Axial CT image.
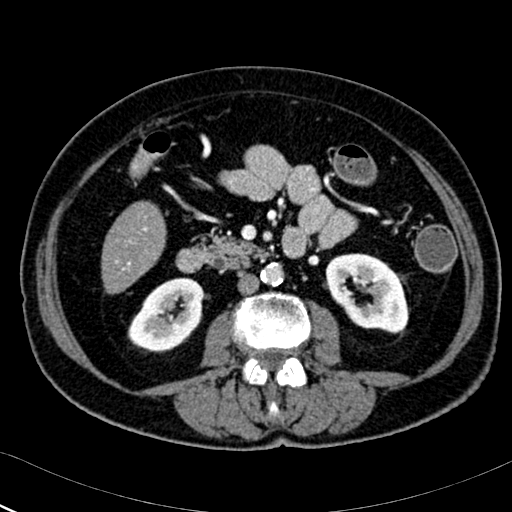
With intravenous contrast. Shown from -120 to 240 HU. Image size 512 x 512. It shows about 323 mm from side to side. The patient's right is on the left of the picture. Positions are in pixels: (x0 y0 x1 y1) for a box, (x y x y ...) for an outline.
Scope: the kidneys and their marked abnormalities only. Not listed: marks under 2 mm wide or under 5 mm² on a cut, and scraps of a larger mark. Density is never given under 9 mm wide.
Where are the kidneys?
Right kidney tissue: outline (177 278 192 279 204 291 204 299 201 300 202 314 199 324 178 344 169 349 148 349 134 342 130 337 130 328 134 319 143 309 146 299 165 281 170 281). Left kidney tissue: outline (350 254 363 254 371 256 368 258 385 264 398 277 404 298 406 300 406 307 408 310 408 321 402 329 396 332 391 332 382 328 364 329 351 318 347 308 342 302 340 302 334 296 332 290 329 288 328 285 326 269 330 263 337 257).
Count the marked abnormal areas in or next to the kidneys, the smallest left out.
None.
No focal abnormality is marked in either kidney on this image.